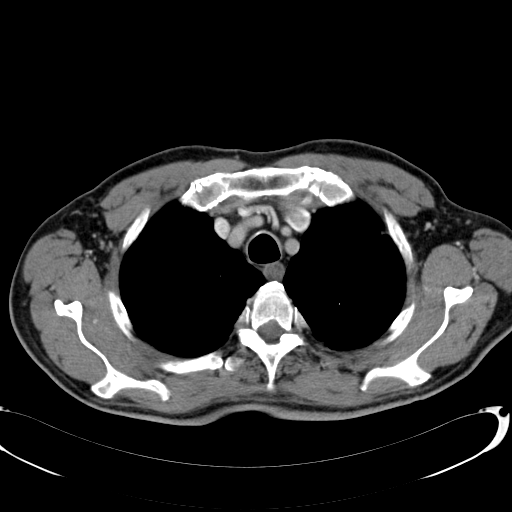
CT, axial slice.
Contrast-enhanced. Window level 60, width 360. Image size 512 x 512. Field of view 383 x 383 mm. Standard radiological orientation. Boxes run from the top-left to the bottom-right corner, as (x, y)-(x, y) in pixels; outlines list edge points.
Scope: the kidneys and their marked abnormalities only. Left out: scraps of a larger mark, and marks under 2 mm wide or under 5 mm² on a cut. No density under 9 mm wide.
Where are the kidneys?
The slice lies above the level of the kidneys, by about 26 cm; no kidney tissue is cut.
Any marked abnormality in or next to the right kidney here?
No.
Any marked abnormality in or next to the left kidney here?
No.